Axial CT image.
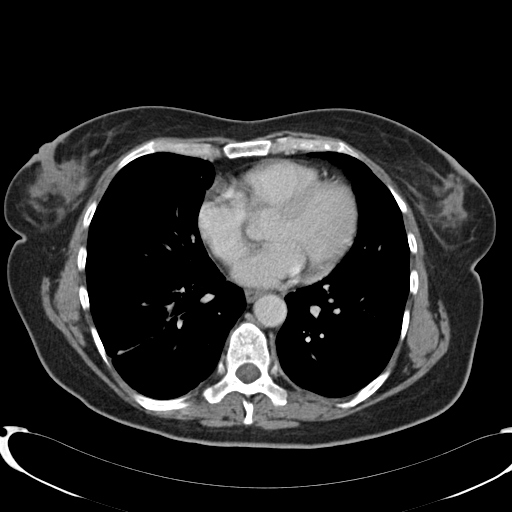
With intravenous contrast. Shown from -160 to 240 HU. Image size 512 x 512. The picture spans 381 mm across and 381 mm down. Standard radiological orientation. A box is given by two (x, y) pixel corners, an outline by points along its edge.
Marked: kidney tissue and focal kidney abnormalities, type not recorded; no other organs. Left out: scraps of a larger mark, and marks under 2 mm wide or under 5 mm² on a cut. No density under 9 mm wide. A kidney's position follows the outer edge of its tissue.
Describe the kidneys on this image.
The slice lies above the level of the kidneys, by roughly 9 cm; no kidney tissue is cut.